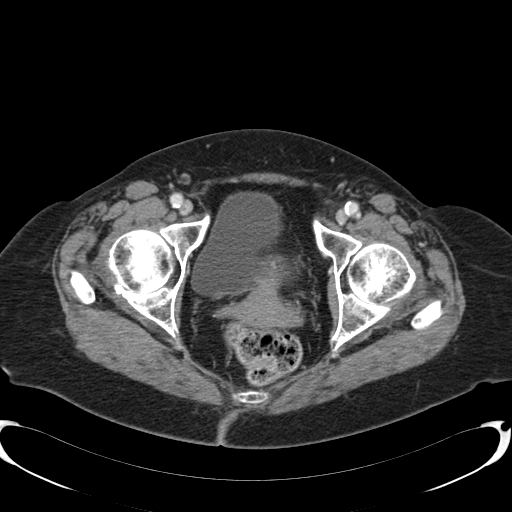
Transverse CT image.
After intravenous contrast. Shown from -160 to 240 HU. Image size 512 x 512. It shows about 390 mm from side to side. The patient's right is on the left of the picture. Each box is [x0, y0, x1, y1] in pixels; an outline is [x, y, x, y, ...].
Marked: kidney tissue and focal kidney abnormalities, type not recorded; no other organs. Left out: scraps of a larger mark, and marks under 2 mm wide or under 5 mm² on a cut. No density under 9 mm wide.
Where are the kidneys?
This slice is roughly 16 cm below the level of the kidney and shows no kidney.
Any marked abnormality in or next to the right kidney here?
No.
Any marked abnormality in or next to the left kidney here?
No.